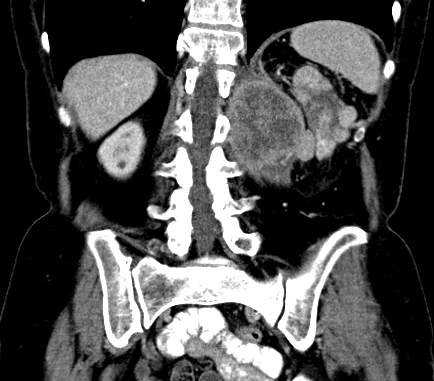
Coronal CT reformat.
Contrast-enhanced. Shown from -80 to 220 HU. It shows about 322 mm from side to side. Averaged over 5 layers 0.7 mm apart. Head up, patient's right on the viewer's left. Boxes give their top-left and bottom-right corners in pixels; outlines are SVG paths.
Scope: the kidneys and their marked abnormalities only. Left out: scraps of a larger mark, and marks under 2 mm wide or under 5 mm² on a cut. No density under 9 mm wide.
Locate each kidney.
Right kidney tissue: x1=96 y1=119 x2=147 y2=179. The left kidney is not seen on this cut.
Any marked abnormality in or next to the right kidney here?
Yes. The right kidney has an abnormality of 6 x 5 mm, at x1=117 y1=160 x2=127 y2=169.
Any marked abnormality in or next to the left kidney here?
No.